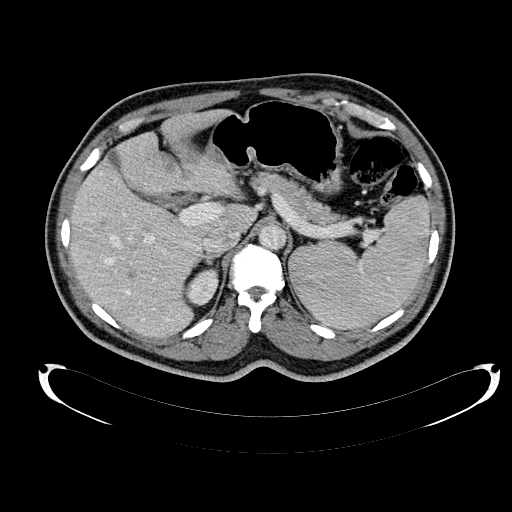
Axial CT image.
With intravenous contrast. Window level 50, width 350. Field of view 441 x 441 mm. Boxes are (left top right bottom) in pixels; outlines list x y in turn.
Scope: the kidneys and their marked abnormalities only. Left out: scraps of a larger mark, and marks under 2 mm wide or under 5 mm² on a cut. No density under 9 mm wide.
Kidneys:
The right renal parenchyma is at (183 269 220 306), cut through its upper third. No left kidney on this image.